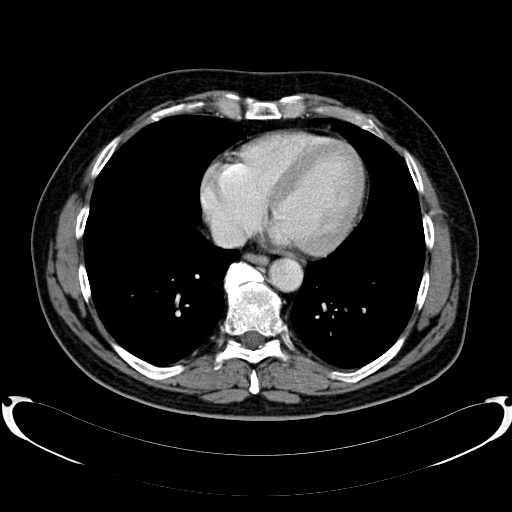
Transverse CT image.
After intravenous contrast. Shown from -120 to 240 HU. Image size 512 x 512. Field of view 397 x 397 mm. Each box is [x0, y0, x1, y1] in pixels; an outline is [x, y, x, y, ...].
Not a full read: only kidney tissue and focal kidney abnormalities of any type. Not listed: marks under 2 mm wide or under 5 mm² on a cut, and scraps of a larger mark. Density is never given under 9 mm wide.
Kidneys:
No kidney is on this slice, which lies about 9 cm above the level of the kidneys.